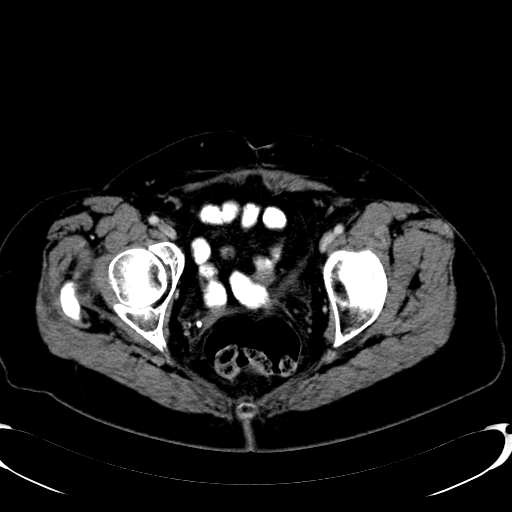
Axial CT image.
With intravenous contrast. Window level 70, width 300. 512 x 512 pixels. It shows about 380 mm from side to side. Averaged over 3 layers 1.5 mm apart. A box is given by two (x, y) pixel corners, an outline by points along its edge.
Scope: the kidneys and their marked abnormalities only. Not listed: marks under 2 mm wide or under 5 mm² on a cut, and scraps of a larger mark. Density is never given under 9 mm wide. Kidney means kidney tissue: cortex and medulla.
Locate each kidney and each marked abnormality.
No kidney is on this slice, which lies about 14 cm below the level of the kidneys.